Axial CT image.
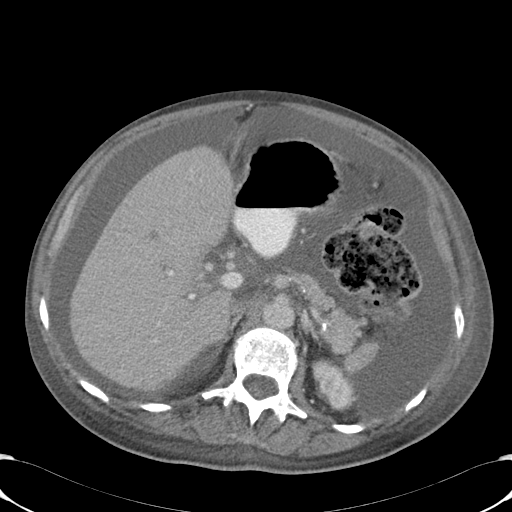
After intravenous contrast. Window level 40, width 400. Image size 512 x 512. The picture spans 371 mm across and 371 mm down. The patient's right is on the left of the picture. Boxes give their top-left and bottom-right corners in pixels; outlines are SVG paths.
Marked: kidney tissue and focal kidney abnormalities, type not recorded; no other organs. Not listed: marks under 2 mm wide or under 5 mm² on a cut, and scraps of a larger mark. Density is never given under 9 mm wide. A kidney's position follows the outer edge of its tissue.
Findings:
The right kidney ends at about this level. Left kidney x1=313 y1=361 x2=352 y2=412, cut through its upper pole.
No focal abnormality is marked in the left kidney on this image.